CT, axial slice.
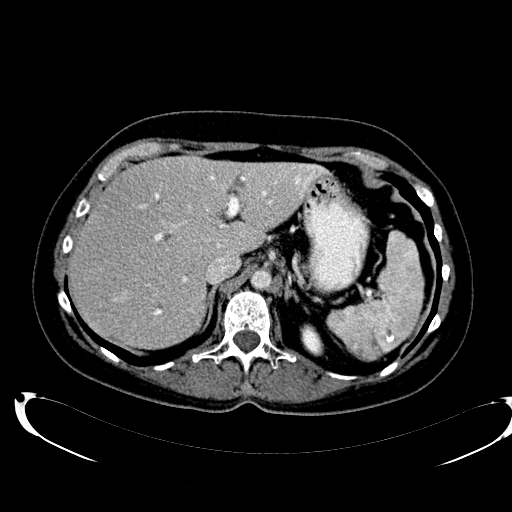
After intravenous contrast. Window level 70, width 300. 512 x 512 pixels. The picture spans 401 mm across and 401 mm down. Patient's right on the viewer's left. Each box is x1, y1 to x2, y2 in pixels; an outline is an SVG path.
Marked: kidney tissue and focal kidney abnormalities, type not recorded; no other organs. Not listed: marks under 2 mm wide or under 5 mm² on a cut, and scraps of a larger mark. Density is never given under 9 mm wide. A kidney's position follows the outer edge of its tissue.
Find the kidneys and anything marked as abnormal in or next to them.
No right kidney on this image. Left kidney tissue: x1=300 y1=326 x2=324 y2=356; the slice crosses its upper pole.
No focal abnormality is marked in the left kidney on this image.